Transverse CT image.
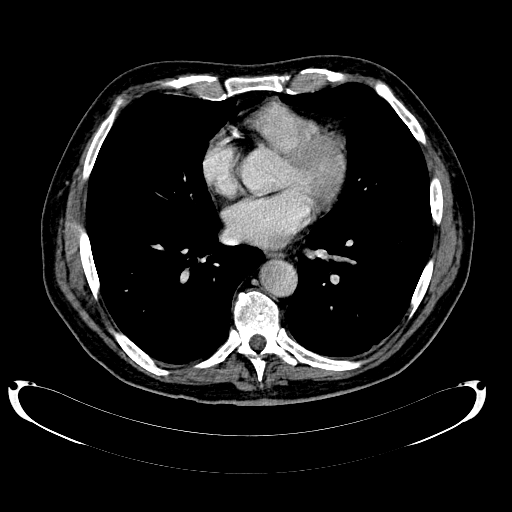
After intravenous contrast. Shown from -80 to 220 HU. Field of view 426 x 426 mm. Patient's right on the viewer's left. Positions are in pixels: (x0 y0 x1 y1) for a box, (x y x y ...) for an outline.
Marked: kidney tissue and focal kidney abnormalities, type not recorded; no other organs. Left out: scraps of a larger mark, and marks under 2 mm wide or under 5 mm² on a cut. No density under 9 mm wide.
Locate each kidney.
The slice lies above the level of the kidneys, by about 10 cm; no kidney tissue is cut.
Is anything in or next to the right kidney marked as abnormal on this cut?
No.
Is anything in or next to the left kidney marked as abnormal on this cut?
No.